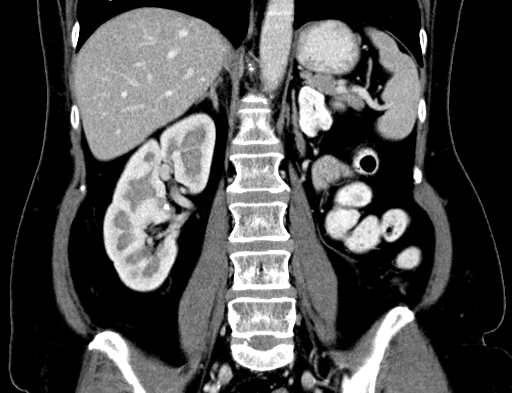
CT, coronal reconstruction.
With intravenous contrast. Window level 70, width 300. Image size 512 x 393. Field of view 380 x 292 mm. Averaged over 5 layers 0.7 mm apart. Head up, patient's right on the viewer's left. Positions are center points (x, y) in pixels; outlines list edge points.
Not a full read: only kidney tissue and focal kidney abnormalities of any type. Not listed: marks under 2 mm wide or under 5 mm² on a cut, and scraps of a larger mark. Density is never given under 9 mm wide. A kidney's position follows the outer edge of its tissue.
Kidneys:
Right kidney tissue: outline (194, 113) (204, 113) (208, 115) (213, 120) (216, 127) (216, 141) (207, 185) (199, 194) (192, 194) (175, 180) (174, 167) (171, 164) (164, 164) (160, 168) (159, 174) (165, 185) (167, 199) (166, 202) (156, 212) (156, 213) (163, 221) (156, 224) (146, 224) (142, 226) (141, 228) (145, 234) (145, 246) (152, 253) (156, 252) (165, 244) (167, 235) (175, 229) (178, 234) (176, 245) (177, 256) (166, 280) (159, 288) (151, 291) (134, 290) (127, 286) (120, 279) (113, 263) (107, 254) (103, 239) (103, 225) (106, 212) (114, 195) (117, 183) (124, 166) (130, 156) (148, 140) (153, 139) (158, 142) (160, 140) (161, 133) (171, 125). The left kidney is absent.
The right kidney shows no marked focal lesion here.